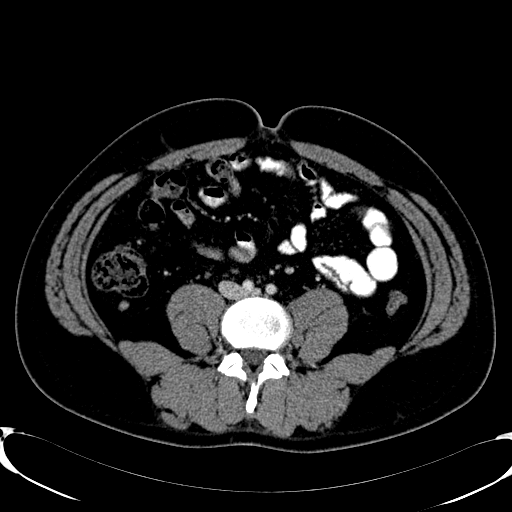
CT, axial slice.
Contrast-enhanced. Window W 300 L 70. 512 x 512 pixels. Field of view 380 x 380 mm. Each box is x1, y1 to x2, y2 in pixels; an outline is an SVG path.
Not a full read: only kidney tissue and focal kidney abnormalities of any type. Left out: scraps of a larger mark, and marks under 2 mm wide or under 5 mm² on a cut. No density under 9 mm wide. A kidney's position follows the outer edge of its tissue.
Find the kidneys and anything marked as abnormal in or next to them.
No kidney is on this slice, which lies roughly 6 cm below the level of the kidneys.